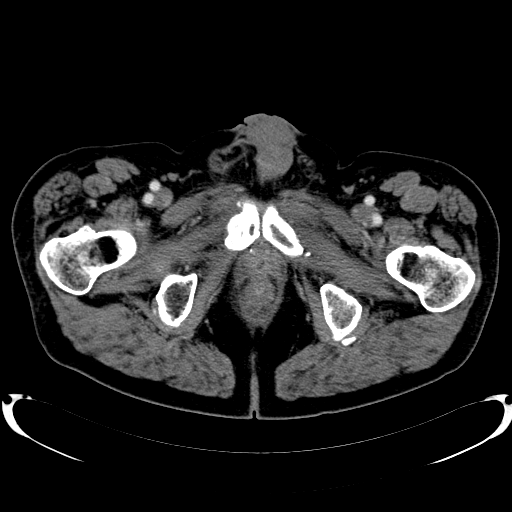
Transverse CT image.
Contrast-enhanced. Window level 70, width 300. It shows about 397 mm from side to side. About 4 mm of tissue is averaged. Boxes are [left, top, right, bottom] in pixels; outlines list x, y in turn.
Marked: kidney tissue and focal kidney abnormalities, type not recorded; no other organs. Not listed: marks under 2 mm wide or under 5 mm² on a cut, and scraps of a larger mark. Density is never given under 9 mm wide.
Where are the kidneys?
This slice is about 20 cm below the level of the kidneys and shows no kidney.
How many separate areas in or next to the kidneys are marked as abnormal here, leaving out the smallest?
None.